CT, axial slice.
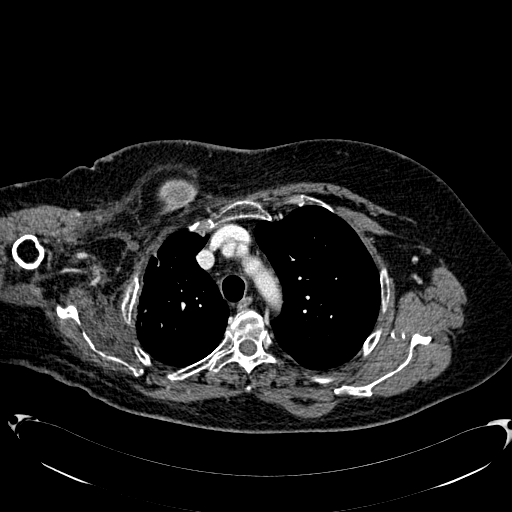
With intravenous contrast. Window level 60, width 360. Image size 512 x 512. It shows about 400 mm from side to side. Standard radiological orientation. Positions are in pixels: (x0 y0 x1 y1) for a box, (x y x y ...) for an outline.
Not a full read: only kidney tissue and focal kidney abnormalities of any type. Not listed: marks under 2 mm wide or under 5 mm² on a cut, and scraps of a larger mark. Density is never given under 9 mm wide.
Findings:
No kidney is on this slice, which lies about 20 cm above the level of the kidneys.